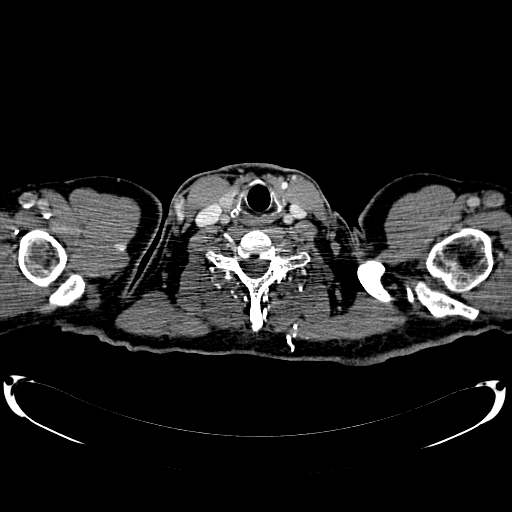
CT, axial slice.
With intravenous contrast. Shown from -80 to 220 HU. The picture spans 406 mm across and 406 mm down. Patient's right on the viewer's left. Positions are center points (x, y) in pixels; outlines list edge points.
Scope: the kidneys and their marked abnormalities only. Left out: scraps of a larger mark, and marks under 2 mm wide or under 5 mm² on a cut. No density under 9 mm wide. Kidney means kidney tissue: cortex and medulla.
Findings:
No kidney is on this slice, which lies about 33 cm above the level of the kidneys.